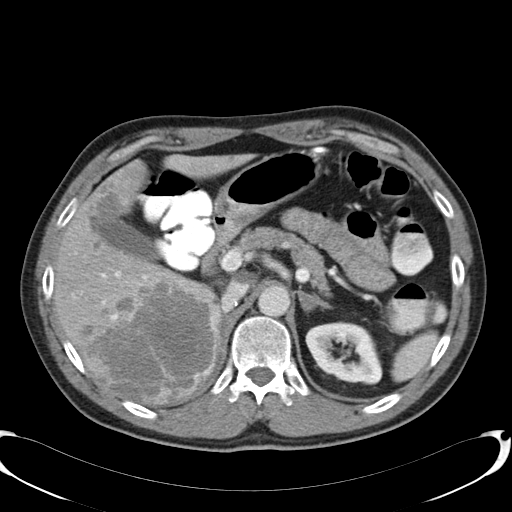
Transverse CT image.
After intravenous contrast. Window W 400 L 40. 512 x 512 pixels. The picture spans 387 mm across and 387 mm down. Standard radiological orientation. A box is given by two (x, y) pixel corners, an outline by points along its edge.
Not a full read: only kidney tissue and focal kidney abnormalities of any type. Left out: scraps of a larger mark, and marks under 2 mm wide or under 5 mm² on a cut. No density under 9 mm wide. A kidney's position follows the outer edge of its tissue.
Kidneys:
The right kidney is absent. Left kidney tissue: (304, 321)-(383, 386).
No focal abnormality is marked in the left kidney on this image.